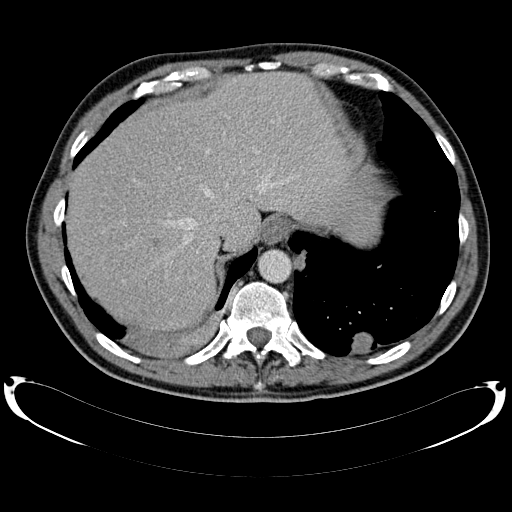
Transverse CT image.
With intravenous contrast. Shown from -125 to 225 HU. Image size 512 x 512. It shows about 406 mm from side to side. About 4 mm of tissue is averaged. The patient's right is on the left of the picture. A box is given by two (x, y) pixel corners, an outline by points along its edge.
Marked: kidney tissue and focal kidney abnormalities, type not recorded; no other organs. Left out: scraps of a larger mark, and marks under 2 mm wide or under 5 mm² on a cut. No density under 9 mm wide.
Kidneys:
The slice lies above the level of the kidneys, by about 4 cm; no kidney tissue is cut.